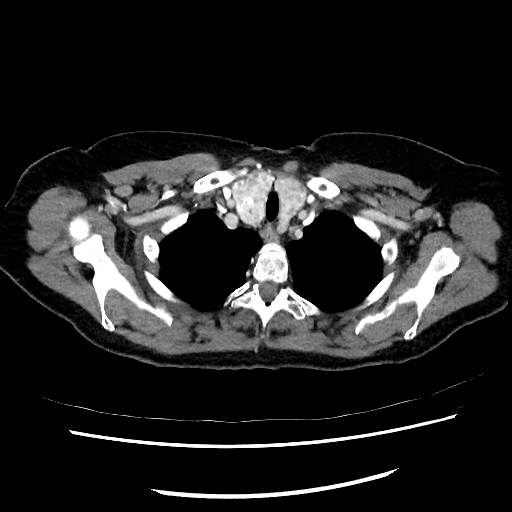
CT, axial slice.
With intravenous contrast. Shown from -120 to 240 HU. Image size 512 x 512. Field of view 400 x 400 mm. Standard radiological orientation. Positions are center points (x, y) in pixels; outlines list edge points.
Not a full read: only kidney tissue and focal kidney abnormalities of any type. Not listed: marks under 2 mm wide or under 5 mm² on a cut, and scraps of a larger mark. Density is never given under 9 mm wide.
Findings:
This slice is roughly 22 cm above the level of the kidneys and shows no kidney.